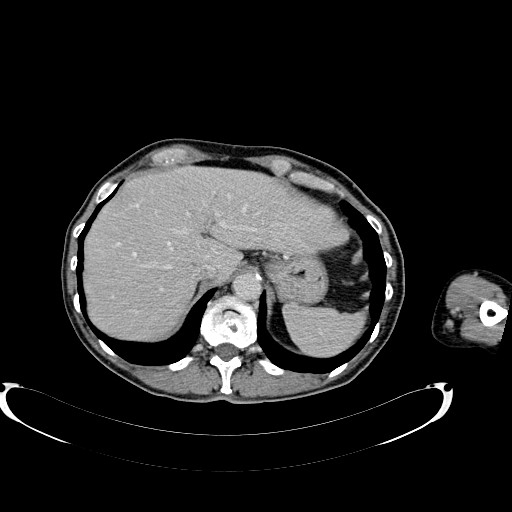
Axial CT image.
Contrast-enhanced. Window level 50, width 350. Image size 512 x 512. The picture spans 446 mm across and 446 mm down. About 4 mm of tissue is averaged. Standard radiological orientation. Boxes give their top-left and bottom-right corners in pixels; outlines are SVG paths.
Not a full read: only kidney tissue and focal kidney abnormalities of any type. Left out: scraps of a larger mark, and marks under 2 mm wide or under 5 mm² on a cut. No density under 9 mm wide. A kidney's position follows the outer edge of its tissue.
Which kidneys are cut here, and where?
This slice is less than 3 cm above the level of the kidneys and shows no kidney.
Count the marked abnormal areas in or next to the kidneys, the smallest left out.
None.